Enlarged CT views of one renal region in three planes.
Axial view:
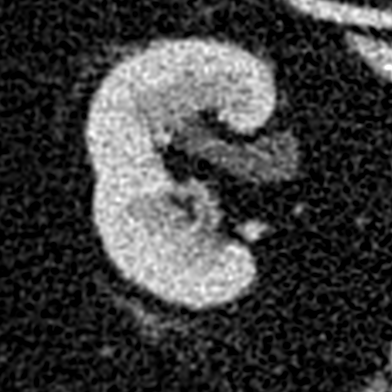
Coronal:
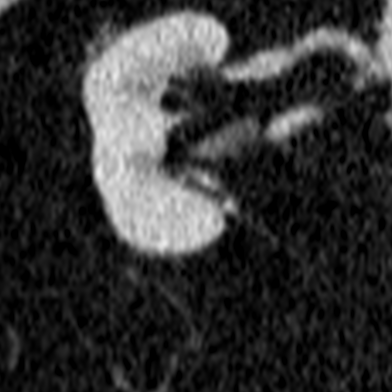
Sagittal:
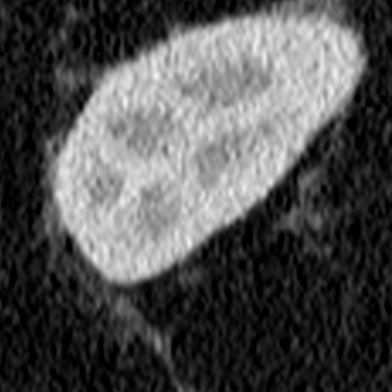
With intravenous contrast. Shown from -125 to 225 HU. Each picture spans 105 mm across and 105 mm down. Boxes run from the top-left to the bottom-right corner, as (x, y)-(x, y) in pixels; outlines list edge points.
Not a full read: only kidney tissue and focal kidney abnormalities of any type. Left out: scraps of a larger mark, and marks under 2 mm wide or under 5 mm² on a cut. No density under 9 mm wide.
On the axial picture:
Right kidney (85, 35)-(280, 311).
No focal abnormality is recorded in the right kidney on this cut.
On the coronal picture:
The right renal parenchyma is at (78, 8)-(232, 261).
No focal abnormality is recorded in the right kidney on this cut.
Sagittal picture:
Right kidney (49, 9)-(371, 286).
No focal abnormality is marked in the right kidney on this image.